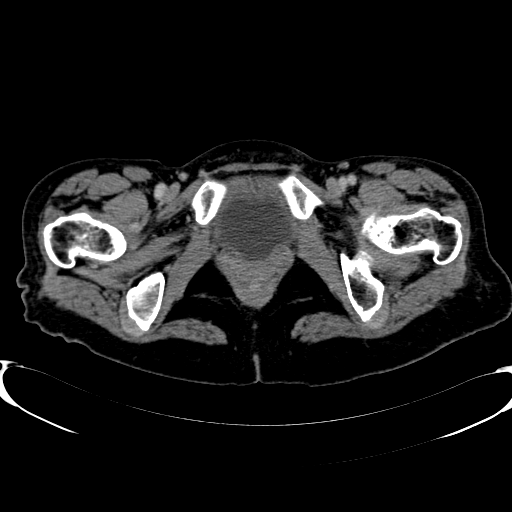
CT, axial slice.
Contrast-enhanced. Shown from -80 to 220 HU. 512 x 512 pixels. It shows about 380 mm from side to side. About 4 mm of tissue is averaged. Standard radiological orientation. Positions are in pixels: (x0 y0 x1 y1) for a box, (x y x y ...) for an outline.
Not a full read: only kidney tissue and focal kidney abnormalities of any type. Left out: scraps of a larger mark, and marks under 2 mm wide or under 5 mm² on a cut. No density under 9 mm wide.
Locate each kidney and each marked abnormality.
This slice is about 17 cm below the level of the kidneys and shows no kidney.